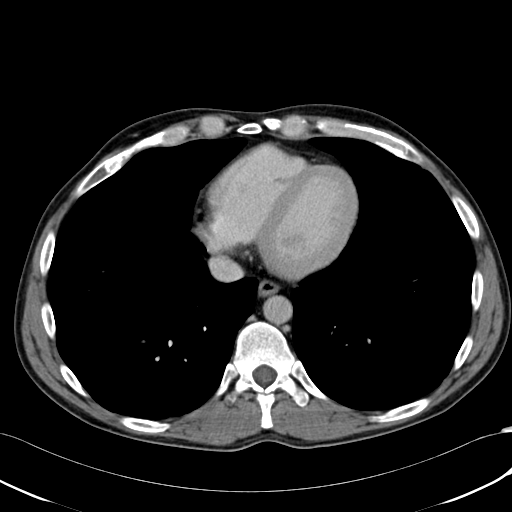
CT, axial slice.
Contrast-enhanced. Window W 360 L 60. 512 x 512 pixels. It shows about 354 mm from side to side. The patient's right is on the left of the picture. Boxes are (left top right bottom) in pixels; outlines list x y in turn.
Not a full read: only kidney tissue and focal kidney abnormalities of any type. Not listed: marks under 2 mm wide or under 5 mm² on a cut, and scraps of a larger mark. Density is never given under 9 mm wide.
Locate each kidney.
No kidney is on this slice, which lies about 8 cm above the level of the kidneys.
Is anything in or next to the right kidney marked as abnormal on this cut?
No.
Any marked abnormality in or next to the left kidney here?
No.